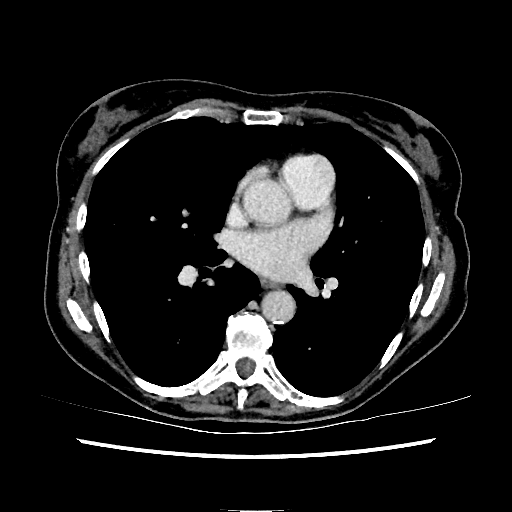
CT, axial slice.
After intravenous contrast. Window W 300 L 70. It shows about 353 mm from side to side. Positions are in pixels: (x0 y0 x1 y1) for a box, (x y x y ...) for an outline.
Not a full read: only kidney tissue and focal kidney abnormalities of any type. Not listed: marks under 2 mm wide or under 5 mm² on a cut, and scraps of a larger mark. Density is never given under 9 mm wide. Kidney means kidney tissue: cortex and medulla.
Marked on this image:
No kidney is on this slice, which lies about 12 cm above the level of the kidneys.